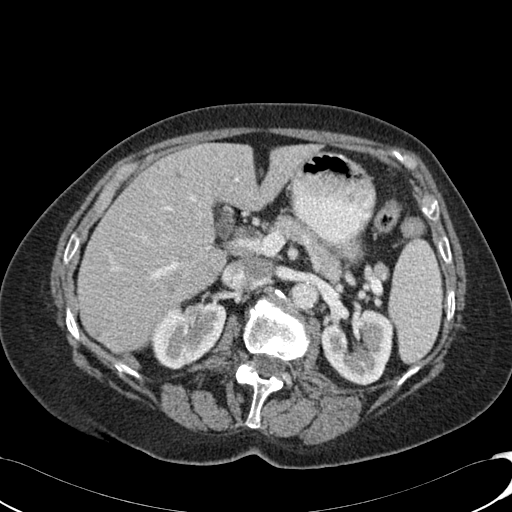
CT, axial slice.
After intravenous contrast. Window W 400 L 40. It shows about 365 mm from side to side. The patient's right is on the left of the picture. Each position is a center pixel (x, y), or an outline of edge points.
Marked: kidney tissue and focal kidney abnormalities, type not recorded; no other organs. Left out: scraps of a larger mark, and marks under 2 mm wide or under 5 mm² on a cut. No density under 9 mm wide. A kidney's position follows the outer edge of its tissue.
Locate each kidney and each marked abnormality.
Right kidney tissue: outline (209, 303) (216, 303) (218, 306) (222, 306) (226, 311) (226, 321) (224, 323) (223, 330) (220, 333) (220, 337) (217, 339) (215, 345) (208, 352) (204, 353) (201, 358) (197, 359) (195, 362) (189, 363) (188, 365) (182, 366) (181, 368) (171, 369) (168, 366) (164, 366) (159, 361) (159, 359) (156, 356) (156, 353) (154, 352) (154, 332) (159, 326) (160, 321) (163, 319) (168, 311) (174, 309) (175, 307) (181, 307) (182, 312) (183, 313) (188, 307) (201, 306); the slice crosses its upper pole. Left kidney tissue: outline (365, 311) (375, 311) (376, 313) (382, 314) (384, 317) (386, 317) (390, 321) (391, 327) (393, 328) (393, 335) (391, 336) (390, 355) (389, 359) (387, 360) (386, 366) (384, 367) (383, 375) (376, 382) (370, 384) (358, 384) (345, 379) (344, 377) (339, 375) (336, 370) (332, 368) (331, 364) (325, 358) (323, 345) (321, 344) (321, 337) (323, 336) (324, 328) (328, 325) (334, 325) (335, 327) (338, 327) (340, 330) (344, 332) (346, 338) (346, 350) (349, 352) (352, 351) (356, 347) (356, 345) (363, 343) (363, 340) (360, 335) (360, 319).
No focal lesion is recorded in the left kidney on this cut.